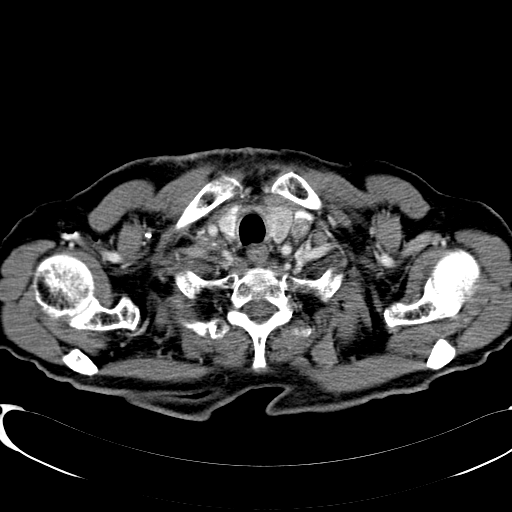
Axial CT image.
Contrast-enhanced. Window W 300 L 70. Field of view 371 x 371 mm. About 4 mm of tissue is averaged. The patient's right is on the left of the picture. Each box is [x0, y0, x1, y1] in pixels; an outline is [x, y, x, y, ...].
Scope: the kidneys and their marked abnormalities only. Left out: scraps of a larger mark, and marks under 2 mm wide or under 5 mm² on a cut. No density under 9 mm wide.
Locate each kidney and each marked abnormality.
This slice is about 24 cm above the level of the kidneys and shows no kidney.